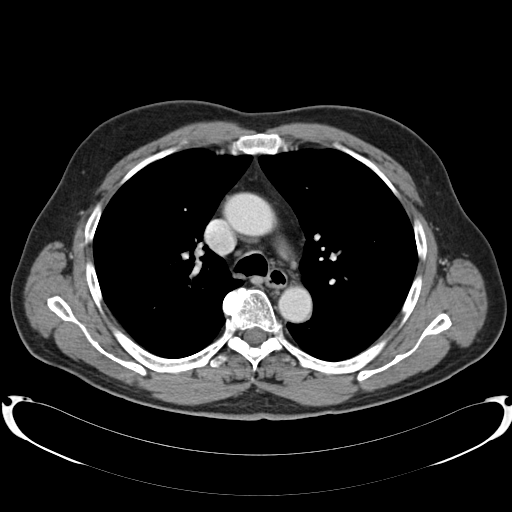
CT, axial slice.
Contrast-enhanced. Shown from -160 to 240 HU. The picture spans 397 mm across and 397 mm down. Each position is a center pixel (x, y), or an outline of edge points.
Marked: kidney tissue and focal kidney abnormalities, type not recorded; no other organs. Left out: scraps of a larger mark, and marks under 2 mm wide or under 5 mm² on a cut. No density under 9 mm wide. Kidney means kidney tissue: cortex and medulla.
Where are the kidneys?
The slice lies above the level of the kidneys, by about 19 cm; no kidney tissue is cut.
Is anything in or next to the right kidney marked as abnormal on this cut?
No.
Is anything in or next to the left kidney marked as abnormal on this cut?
No.